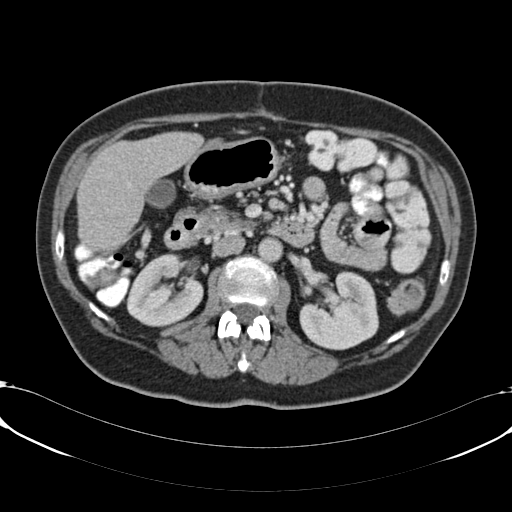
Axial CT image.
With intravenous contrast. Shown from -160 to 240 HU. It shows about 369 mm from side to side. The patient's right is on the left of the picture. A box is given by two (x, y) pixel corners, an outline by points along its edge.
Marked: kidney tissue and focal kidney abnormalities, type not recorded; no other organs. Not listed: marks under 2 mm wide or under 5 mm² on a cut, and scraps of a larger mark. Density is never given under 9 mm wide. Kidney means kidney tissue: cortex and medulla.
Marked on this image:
Right kidney (125, 252)-(206, 329), at the level of its middle third. Left kidney (298, 270)-(381, 352), cut through its middle third.
No focal abnormality is marked in either kidney on this image.